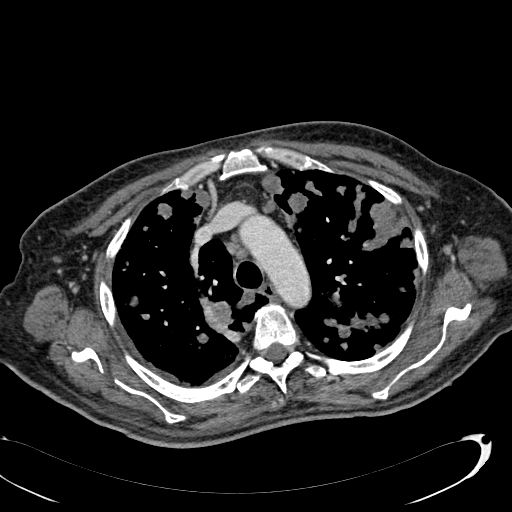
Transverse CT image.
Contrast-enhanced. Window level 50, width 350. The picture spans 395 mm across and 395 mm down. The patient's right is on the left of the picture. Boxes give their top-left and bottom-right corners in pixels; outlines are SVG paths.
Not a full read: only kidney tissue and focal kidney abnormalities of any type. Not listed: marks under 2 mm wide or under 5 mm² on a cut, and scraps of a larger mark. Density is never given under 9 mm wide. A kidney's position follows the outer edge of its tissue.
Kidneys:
This slice is about 19 cm above the level of the kidneys and shows no kidney.